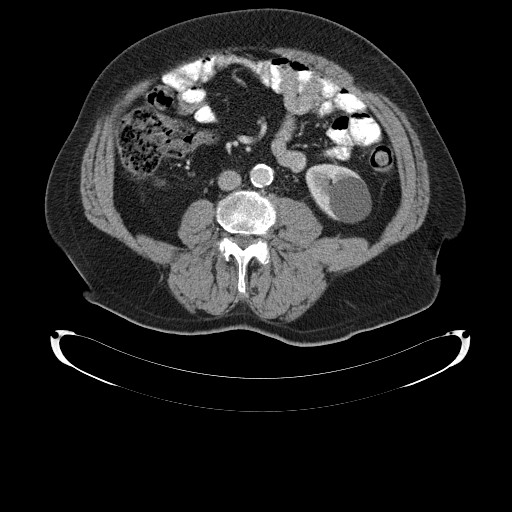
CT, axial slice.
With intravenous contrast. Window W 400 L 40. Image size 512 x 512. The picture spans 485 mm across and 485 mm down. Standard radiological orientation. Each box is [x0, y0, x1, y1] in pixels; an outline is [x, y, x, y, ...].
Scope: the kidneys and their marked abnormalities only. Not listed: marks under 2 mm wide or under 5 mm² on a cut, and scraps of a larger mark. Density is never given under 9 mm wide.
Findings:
Right kidney tissue: [157, 179, 167, 187]. Left kidney tissue: outline [317, 165, 335, 165, 349, 169, 356, 175, 348, 176, 338, 181, 326, 193, 329, 196, 329, 206, 333, 213, 340, 221, 332, 218, 319, 206, 308, 187, 306, 178, 307, 171, 311, 167]; the slice crosses its lower third.
46 x 44 mm focal abnormality of the left kidney, posterolateral part, outline [347, 176, 357, 176, 364, 181, 369, 190, 370, 198, 372, 201, 370, 214, 359, 222, 341, 221, 333, 214, 329, 207, 329, 197, 326, 193, 327, 190, 334, 183]; average density 5 HU, close to water in density.
No focal abnormality is recorded in the right kidney on this cut.